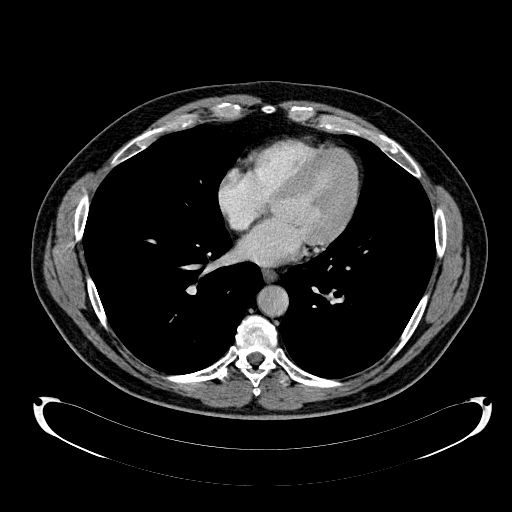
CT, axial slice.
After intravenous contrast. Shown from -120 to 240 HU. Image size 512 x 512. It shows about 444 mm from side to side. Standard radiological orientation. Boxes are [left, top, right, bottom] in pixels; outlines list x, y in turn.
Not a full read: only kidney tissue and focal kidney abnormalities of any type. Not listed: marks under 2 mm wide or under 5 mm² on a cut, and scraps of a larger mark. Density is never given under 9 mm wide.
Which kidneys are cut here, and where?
No kidney is on this slice, which lies about 12 cm above the level of the kidneys.
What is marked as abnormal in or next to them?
None.